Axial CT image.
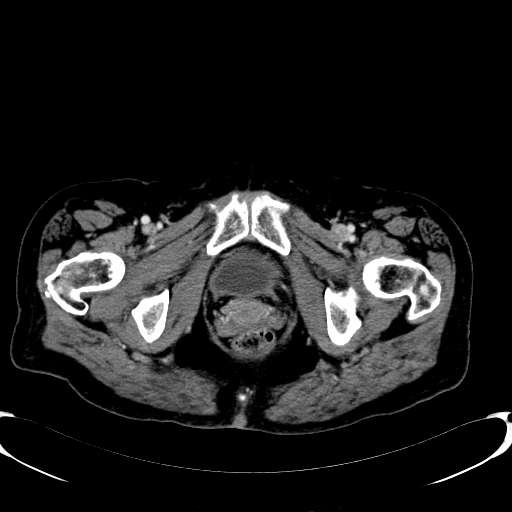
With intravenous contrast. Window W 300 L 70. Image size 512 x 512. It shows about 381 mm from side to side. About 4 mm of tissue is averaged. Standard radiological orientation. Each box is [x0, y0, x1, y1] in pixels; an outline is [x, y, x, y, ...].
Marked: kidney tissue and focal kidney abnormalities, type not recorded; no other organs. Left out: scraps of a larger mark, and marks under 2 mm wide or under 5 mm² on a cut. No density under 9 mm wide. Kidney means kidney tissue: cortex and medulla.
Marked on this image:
No kidney is on this slice, which lies about 16 cm below the level of the kidney.